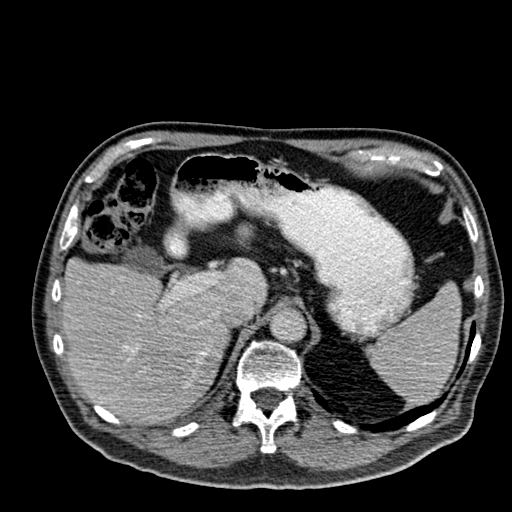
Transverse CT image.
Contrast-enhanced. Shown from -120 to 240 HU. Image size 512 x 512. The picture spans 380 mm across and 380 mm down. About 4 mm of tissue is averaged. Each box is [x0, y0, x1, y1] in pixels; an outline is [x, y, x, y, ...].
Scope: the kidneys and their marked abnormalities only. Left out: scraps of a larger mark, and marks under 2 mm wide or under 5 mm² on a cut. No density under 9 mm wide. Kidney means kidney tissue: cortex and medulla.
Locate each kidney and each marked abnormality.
This slice is less than 3 cm above the level of the kidney and shows no kidney.